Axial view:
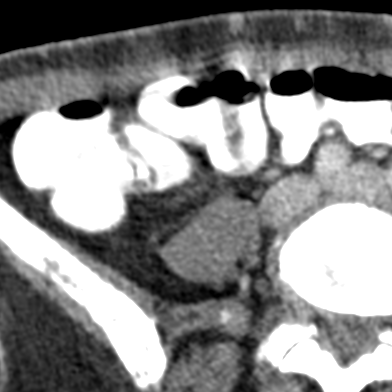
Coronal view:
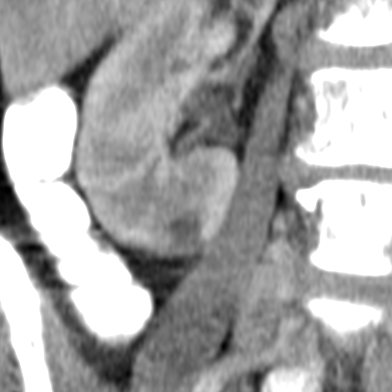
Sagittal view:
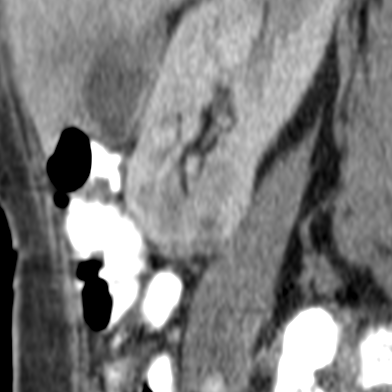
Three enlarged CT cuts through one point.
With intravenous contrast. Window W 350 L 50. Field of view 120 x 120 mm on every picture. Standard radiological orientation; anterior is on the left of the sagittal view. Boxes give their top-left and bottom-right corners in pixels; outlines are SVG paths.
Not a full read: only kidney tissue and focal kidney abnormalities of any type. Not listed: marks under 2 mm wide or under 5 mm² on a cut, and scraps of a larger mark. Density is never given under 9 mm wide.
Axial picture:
No right kidney tissue is outlined on this cut, only the lesion.
10 x 3 mm lesion of the right kidney, at x1=183 y1=185 x2=221 y2=199.
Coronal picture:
Right kidney tissue: outline M173 0H201L203 2L201 7L202 21L209 28L202 32L201 51L199 53L183 54L169 63L168 103L170 130L153 144L152 149L160 159L173 163L174 167L177 169L194 155L183 148L227 147L237 162V174L232 184L231 199L228 207L212 239L189 253L165 255L150 250H142L135 245L120 244L104 225L86 189L79 184L80 178L78 174L83 140L81 123L87 106L86 100L88 96L85 90L92 85L96 70L107 60L110 51L127 37L144 15Z.
Lesion of the right kidney, lower third, 10 x 9 mm, at x1=167 y1=213 x2=202 y2=247.
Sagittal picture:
Right kidney tissue: outline M214 0H338L328 27L320 65L318 68L312 70L306 79L287 120V125L265 149L251 183L247 200L232 228L230 238L222 241L207 253L195 255L187 259L168 245L160 244L129 208L127 172L139 149L149 105L163 65L167 60L173 34L181 27L189 10L202 3Z (partly outside the picture).
Right renal lesion, at x1=199 y1=219 x2=218 y2=237; only its edge is cut here.